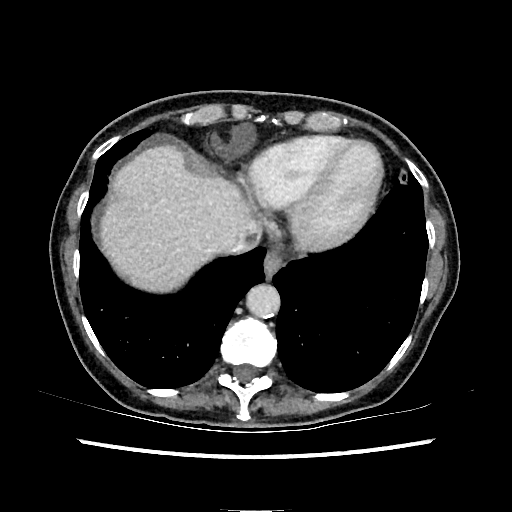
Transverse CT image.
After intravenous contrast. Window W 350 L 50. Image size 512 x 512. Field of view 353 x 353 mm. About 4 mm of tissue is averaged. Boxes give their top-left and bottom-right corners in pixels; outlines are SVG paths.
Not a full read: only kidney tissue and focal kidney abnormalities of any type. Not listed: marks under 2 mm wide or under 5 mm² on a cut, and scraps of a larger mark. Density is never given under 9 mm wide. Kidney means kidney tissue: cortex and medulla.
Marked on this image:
The slice lies above the level of the kidneys, by about 5 cm; no kidney tissue is cut.